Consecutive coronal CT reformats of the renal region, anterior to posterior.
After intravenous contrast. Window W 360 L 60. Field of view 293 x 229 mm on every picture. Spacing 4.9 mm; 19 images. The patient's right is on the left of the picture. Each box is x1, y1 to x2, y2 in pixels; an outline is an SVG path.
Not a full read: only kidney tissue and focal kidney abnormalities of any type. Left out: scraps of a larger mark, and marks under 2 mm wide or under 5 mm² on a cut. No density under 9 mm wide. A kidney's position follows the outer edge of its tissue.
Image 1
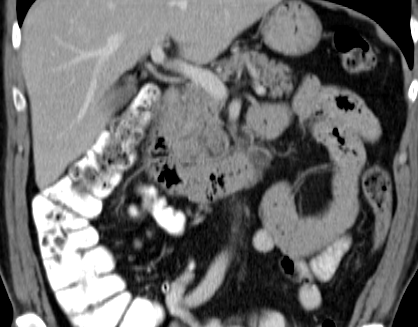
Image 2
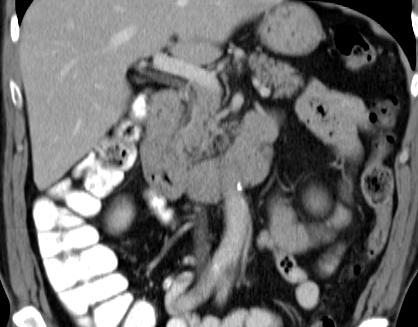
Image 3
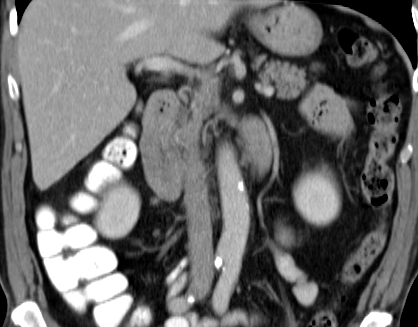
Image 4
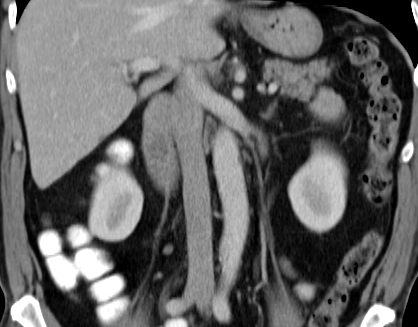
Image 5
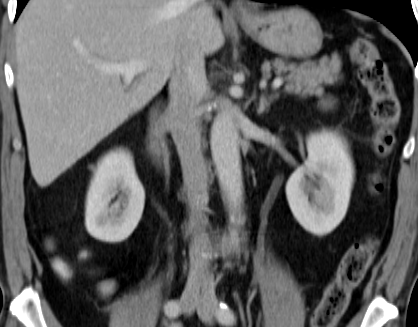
The right kidney comes into view on image 2. The left kidney comes into view on image 3. On image 4, right kidney x1=88 y1=162 x2=145 y2=244 and left kidney x1=287 y1=143 x2=348 y2=235. Images 1 to 5: no focal abnormality recorded.
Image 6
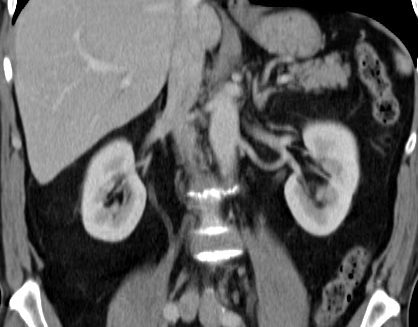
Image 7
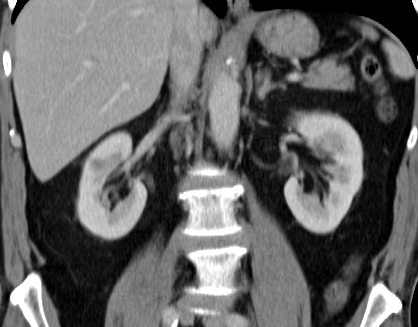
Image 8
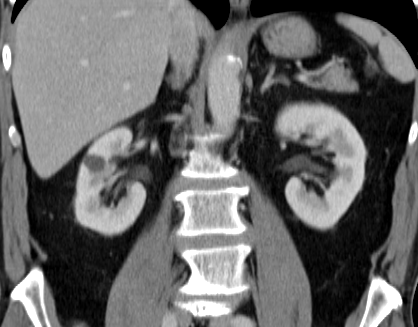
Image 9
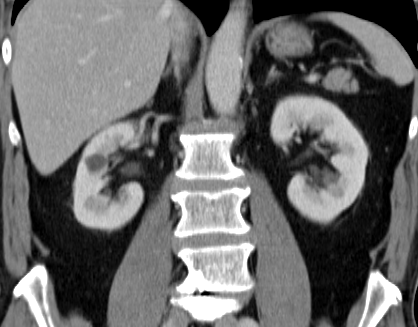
On image 9, right kidney outline M118 122L133 123L135 127V135L133 139L111 155L108 160L103 154L96 153L87 157L84 163L88 170L92 173H96L107 165L108 166L104 185L101 191L102 194L107 195L111 199H116L123 188L129 182H138L143 190V200L132 219L120 228L112 231H106L102 229H91L77 220L73 210L74 184L77 168L83 155L84 149L90 142V140L100 131Z and left kidney x1=269 y1=94 x2=370 y2=226. The right kidney has a focal abnormality of 17 x 14 mm, anterolateral middle third, on images 7 to 9, widest on image 8 at outline M92 153L102 156L106 160L107 164L103 171H100L98 173H90L83 164L84 157L87 154Z; mean about 15 HU, darker than the nearby kidney tissue (about 120 HU).
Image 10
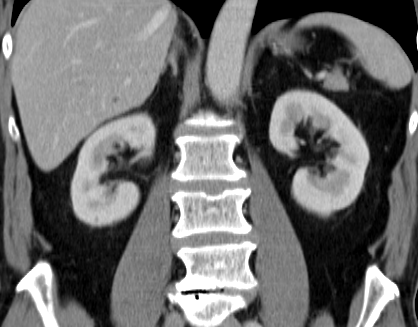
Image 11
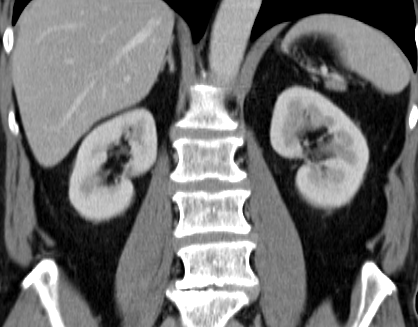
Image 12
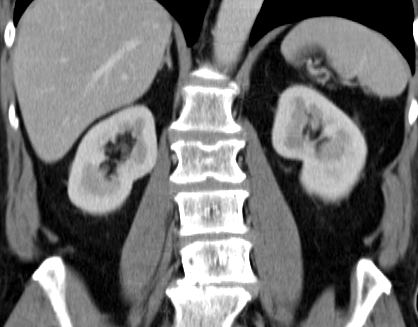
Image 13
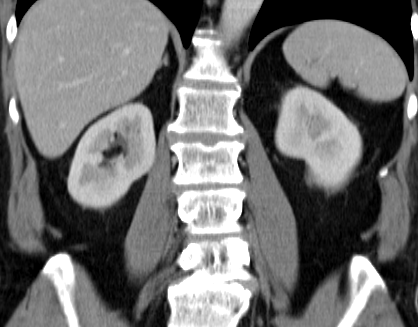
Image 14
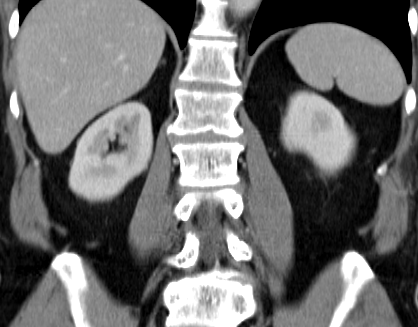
Image 11: right kidney x1=67 y1=106 x2=159 y2=223 and left kidney x1=268 y1=84 x2=371 y2=211.
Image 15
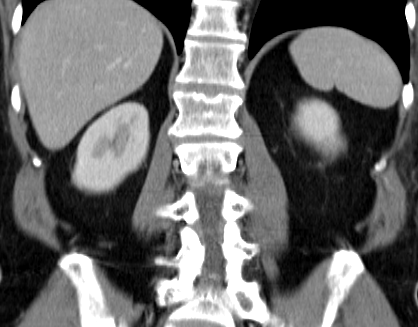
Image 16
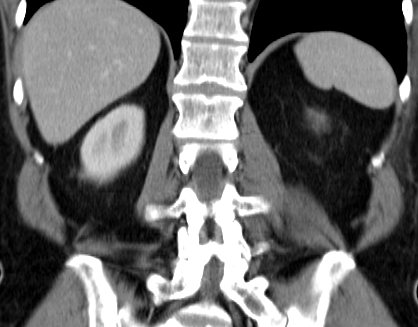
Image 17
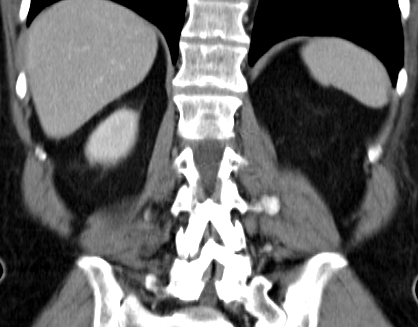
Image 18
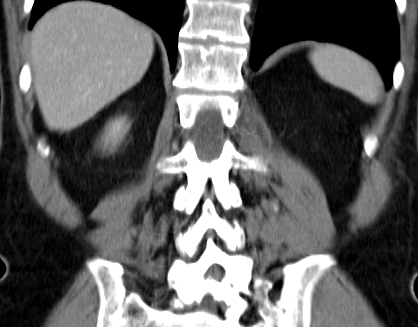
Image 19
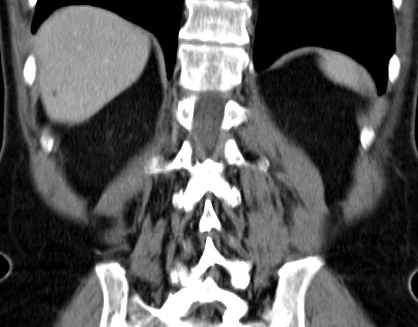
On image 18, right kidney x1=107 y1=119 x2=125 y2=142. No focal abnormality is marked on images 15 to 19. The left kidney ends on image 15. Right kidney: last seen on image 18.
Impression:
Right kidney: about 11.5 cm long, about 160 mL of kidney tissue, one marked focal abnormality seen on these images.
The left kidney measures about 11.5 cm from pole to pole (tissue volume about 160 mL), with no marked focal abnormalities.